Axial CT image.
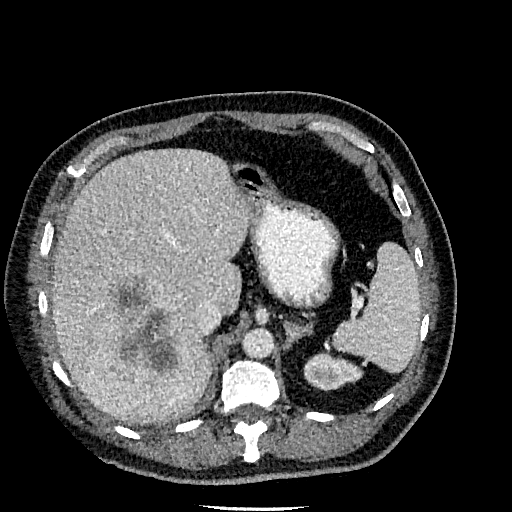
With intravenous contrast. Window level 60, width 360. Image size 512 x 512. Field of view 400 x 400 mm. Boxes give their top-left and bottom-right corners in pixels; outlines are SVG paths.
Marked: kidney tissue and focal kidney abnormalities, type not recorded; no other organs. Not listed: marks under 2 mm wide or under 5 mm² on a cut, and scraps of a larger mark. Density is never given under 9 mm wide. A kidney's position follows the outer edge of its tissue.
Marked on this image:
No right kidney on this image. Left kidney x1=303 y1=353 x2=362 y2=391; the slice crosses its upper pole.
The left kidney shows no marked lesion here.